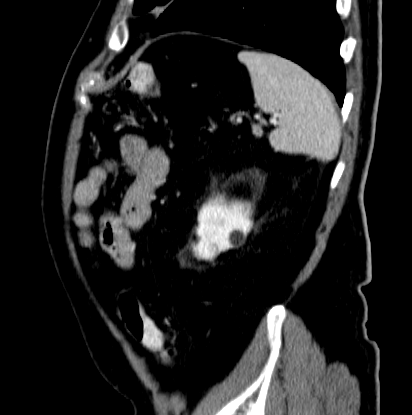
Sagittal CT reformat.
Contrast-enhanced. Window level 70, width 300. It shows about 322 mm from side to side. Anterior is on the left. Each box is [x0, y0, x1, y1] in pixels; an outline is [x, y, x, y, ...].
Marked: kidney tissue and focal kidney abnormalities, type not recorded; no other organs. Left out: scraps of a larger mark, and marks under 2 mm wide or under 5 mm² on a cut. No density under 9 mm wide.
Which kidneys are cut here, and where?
Left kidney tissue: outline [218, 197, 221, 197, 228, 203, 246, 204, 250, 208, 251, 227, 247, 237, 243, 236, 242, 233, 238, 230, 232, 231, 230, 234, 230, 241, 233, 247, 222, 252, 219, 252, 212, 259, 203, 259, 195, 253, 194, 248, 198, 239, 196, 232, 198, 217, 203, 205, 207, 203, 209, 200, 214, 200].
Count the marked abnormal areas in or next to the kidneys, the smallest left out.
One.
- The left kidney has an abnormality of 1.4 x 1.2 cm, posterior part, at [228, 229, 246, 248]; mean about -5 HU, hypodense to the adjacent parenchyma (190 HU).